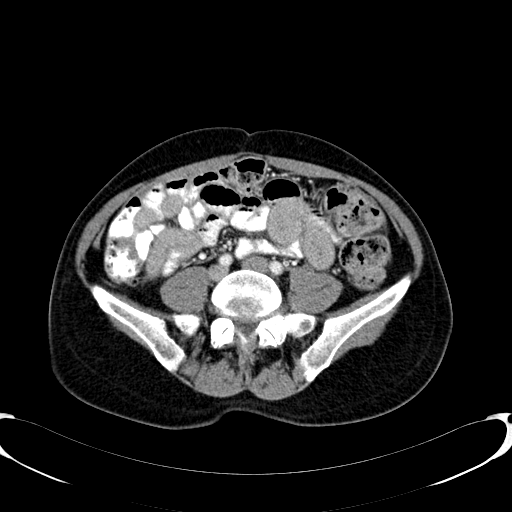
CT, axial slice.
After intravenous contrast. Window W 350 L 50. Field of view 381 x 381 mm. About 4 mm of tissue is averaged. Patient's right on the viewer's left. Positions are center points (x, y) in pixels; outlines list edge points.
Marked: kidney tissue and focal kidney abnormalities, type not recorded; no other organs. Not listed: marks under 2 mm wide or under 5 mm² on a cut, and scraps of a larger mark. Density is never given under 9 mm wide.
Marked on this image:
The slice lies below the level of the kidneys, by about 5 cm; no kidney tissue is cut.